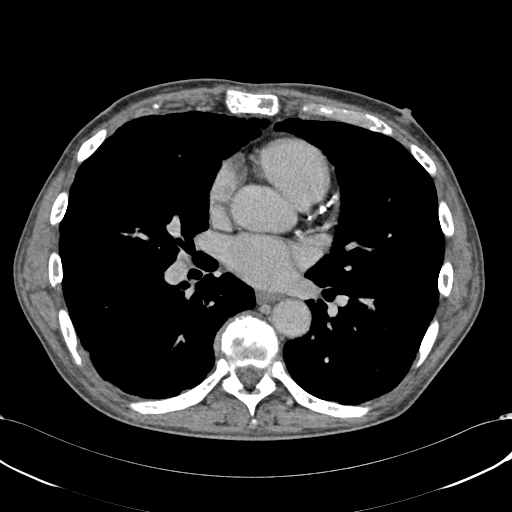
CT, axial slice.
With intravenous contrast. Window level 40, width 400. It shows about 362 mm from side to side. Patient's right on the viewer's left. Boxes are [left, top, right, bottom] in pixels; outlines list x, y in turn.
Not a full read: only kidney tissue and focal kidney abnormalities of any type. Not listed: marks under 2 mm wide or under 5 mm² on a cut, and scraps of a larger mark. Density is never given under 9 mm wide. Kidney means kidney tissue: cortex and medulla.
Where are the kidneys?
This slice is roughly 12 cm above the level of the kidneys and shows no kidney.
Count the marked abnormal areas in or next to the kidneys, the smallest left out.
None.